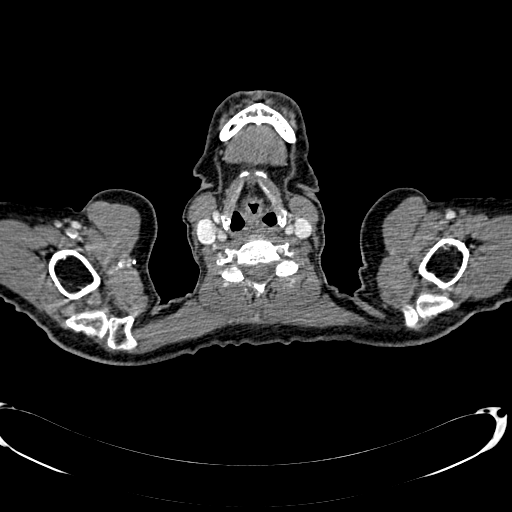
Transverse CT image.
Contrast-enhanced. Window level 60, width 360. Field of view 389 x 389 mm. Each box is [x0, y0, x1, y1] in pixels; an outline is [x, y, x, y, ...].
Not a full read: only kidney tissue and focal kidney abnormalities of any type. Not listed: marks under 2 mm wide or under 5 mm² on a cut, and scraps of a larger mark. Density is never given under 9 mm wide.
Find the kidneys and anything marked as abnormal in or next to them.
The slice lies above the level of the kidney, by roughly 32 cm; no kidney tissue is cut.